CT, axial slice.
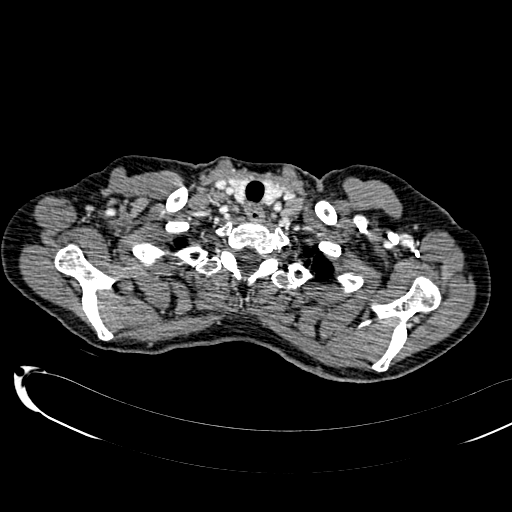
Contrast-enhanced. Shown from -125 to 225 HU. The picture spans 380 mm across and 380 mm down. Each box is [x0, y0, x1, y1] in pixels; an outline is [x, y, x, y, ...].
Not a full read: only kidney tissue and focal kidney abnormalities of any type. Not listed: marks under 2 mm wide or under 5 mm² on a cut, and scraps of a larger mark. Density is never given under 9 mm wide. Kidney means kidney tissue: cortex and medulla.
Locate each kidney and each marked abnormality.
This slice is about 24 cm above the level of the kidneys and shows no kidney.